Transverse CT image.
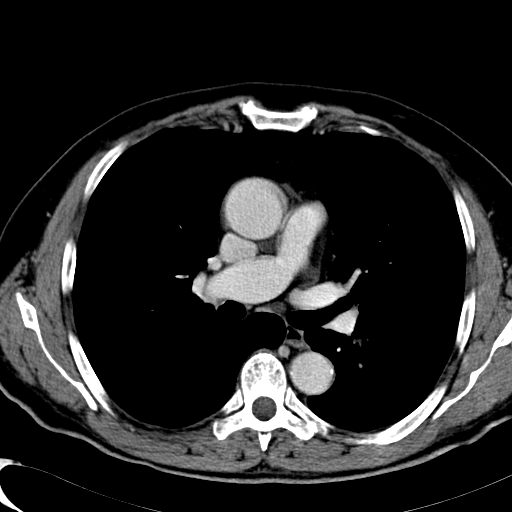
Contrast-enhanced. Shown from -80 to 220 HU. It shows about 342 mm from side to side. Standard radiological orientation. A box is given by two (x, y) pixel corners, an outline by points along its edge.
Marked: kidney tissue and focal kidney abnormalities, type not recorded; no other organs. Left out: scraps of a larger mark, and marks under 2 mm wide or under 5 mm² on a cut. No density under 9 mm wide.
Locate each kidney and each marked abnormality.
This slice is about 15 cm above the level of the kidneys and shows no kidney.